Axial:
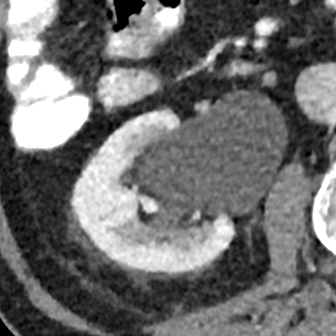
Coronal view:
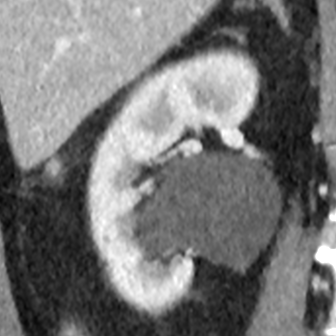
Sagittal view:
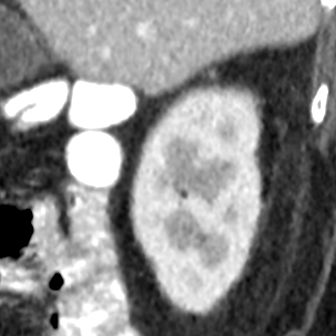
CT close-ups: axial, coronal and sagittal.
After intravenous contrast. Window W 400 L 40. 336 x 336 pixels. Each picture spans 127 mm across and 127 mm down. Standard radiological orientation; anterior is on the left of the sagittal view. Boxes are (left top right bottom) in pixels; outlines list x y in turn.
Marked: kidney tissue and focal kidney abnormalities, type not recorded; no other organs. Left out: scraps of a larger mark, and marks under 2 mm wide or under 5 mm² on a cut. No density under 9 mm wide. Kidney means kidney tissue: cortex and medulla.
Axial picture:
Right kidney (69 107 236 277), at the level of its mid portion.
The right kidney shows no marked focal abnormality here.
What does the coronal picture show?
Right kidney (87 50 259 317).
No focal abnormality is recorded in the right kidney on this cut.
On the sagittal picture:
Right kidney tissue: (128 87 266 316).
No focal abnormality is marked in the right kidney on this image.